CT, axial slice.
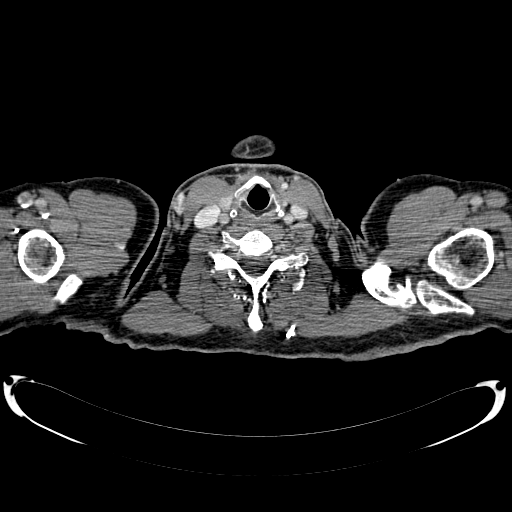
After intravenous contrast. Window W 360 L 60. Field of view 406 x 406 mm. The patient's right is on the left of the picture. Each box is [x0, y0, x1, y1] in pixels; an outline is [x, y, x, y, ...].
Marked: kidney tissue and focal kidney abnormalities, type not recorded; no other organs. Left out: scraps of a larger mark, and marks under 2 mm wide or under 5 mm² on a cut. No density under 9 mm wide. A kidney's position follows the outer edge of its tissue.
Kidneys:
The slice lies above the level of the kidneys, by roughly 33 cm; no kidney tissue is cut.